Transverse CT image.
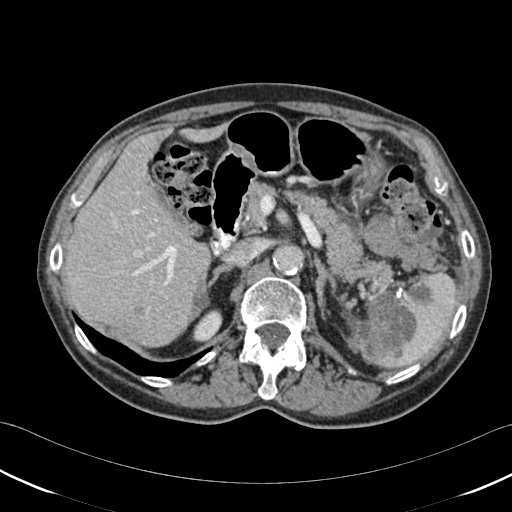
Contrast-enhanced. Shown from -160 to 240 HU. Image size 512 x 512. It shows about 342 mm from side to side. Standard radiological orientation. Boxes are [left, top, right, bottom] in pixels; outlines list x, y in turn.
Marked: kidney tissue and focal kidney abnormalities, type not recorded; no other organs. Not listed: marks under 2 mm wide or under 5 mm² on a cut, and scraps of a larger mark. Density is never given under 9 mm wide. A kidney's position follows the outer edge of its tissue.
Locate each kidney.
The right renal parenchyma is at [190, 309, 224, 343], at the level of its upper pole. No left kidney on this image.
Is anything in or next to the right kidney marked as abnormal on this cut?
No. The right kidney shows no marked abnormality here.
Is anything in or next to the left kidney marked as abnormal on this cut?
No.